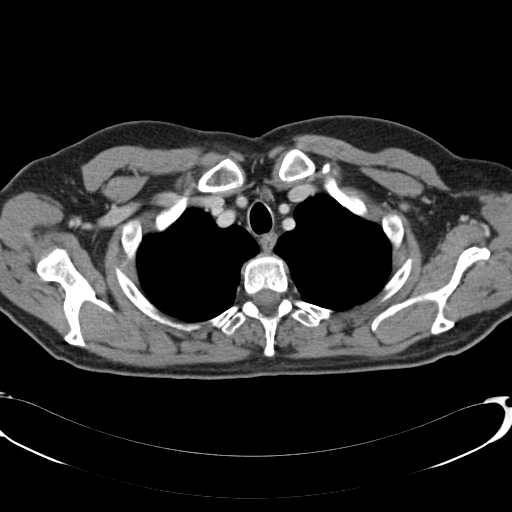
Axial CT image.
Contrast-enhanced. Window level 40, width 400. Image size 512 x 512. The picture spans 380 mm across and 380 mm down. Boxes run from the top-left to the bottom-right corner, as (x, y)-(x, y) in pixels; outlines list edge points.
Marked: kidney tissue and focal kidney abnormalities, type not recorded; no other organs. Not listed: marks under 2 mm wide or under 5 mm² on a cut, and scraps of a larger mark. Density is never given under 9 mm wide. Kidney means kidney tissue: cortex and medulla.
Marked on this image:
The slice lies above the level of the kidneys, by roughly 22 cm; no kidney tissue is cut.